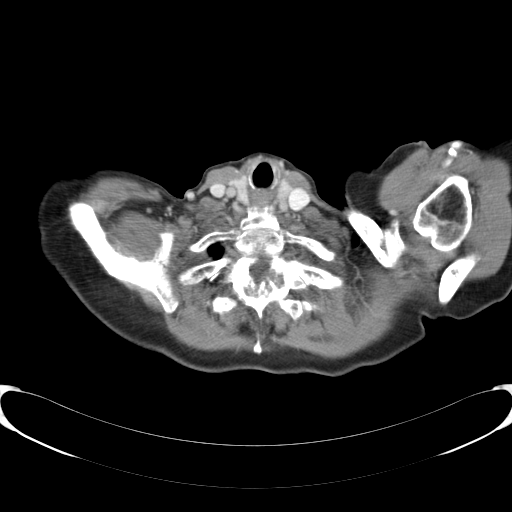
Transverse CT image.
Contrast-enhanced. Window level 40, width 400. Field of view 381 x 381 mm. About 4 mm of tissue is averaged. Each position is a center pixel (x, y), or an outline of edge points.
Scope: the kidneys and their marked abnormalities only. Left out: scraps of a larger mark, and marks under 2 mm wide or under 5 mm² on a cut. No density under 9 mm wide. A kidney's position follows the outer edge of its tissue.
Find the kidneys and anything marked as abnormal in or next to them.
The slice lies above the level of the kidneys, by roughly 20 cm; no kidney tissue is cut.